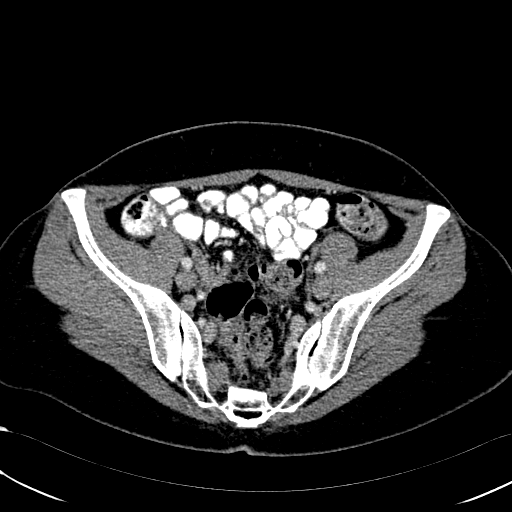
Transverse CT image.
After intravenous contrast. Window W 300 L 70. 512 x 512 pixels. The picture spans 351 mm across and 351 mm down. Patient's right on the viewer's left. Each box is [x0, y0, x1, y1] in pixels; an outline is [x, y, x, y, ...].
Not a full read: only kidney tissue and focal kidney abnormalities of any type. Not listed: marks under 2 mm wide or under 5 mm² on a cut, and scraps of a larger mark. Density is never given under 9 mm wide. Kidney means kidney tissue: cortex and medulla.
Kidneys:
No kidney is on this slice, which lies about 10 cm below the level of the kidneys.